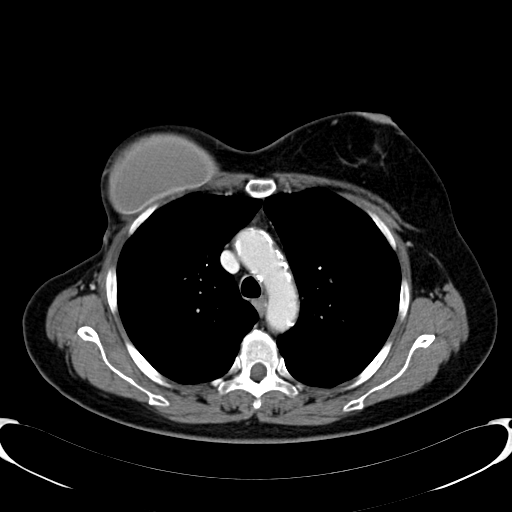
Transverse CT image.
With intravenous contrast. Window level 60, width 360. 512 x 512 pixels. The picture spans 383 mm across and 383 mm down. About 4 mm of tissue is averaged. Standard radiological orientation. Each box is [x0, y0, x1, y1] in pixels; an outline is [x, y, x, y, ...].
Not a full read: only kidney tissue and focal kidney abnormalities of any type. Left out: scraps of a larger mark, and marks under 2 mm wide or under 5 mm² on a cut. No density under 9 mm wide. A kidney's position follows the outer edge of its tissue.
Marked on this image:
No kidney is on this slice, which lies about 19 cm above the level of the kidneys.